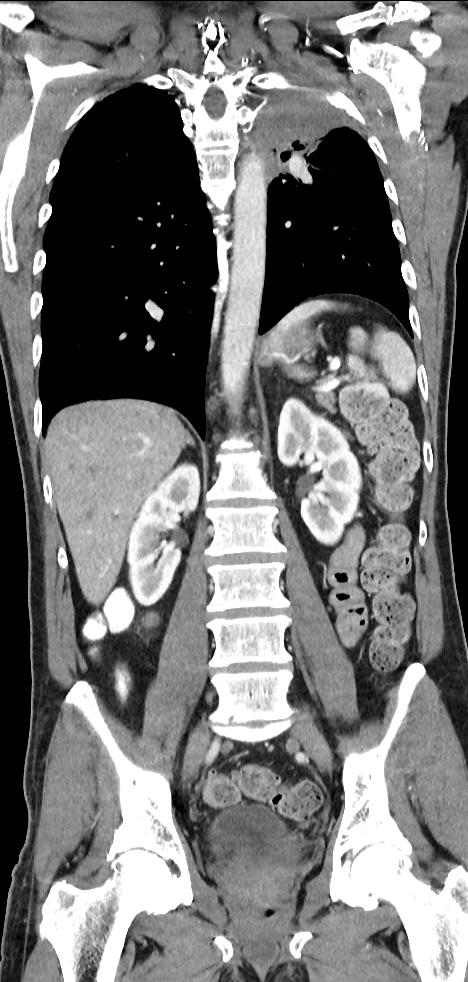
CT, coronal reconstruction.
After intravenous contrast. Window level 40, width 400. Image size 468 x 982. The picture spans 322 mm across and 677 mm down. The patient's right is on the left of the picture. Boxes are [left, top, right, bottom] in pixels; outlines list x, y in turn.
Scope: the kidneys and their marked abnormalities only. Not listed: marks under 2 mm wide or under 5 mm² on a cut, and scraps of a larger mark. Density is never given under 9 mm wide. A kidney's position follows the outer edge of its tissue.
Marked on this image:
The right renal parenchyma is at [126, 463, 202, 608]. The left renal parenchyma is at [276, 396, 363, 547].
No lesion is recorded in the left kidney on this cut.